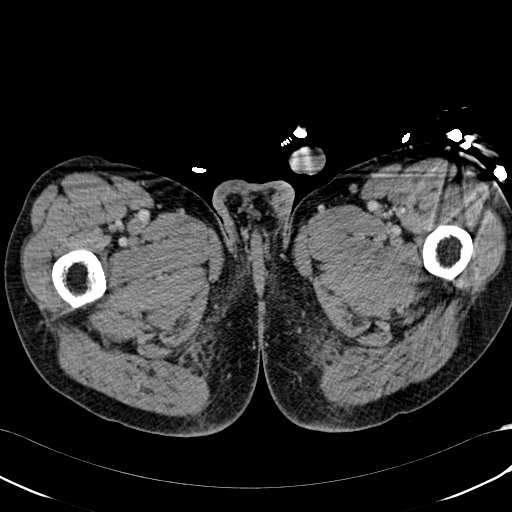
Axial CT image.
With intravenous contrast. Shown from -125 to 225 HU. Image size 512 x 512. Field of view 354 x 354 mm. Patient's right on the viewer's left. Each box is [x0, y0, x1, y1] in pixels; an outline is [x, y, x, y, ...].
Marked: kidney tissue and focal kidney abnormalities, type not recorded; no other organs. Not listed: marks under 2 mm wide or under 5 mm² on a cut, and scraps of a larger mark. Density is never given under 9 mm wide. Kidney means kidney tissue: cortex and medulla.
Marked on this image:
No kidney is on this slice, which lies roughly 25 cm below the level of the kidneys.